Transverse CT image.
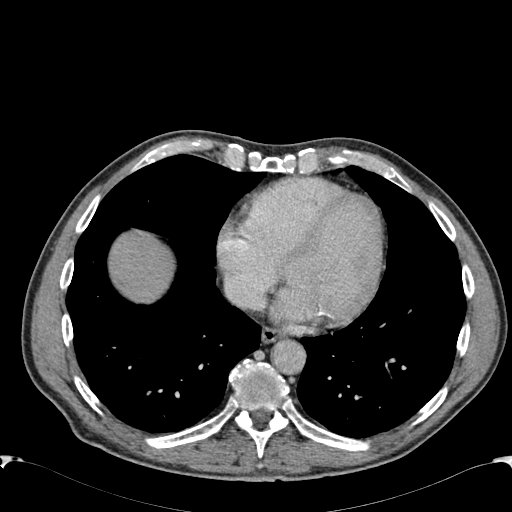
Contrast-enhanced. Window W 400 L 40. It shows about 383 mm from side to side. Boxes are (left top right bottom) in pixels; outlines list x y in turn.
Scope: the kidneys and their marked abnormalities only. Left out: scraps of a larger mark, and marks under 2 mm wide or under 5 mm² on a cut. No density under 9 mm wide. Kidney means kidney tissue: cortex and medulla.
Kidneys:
No kidney is on this slice, which lies roughly 6 cm above the level of the kidneys.